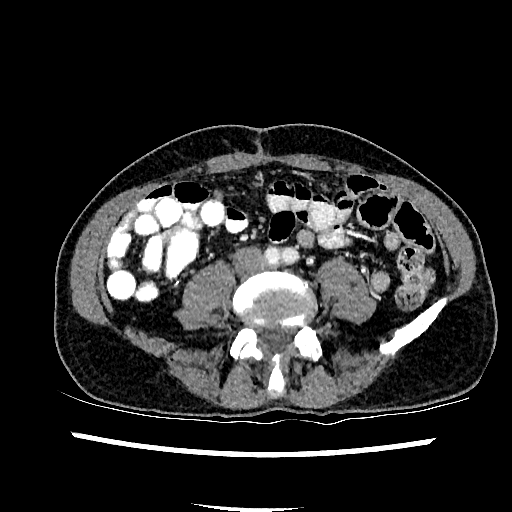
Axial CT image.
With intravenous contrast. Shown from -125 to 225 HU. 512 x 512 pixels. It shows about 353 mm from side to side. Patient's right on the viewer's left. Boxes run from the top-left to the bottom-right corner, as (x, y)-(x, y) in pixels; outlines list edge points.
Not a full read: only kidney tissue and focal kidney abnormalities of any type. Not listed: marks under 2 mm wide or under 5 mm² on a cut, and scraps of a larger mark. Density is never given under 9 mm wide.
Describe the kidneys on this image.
No kidney is on this slice, which lies roughly 4 cm below the level of the kidneys.